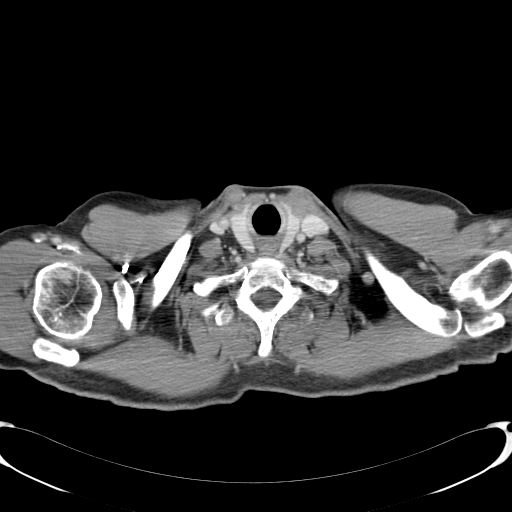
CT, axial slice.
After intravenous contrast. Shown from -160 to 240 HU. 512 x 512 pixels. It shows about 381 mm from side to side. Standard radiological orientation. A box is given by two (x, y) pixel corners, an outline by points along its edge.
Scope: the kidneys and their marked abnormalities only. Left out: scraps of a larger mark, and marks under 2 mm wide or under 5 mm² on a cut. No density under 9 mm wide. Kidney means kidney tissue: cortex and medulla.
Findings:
This slice is about 29 cm above the level of the kidneys and shows no kidney.